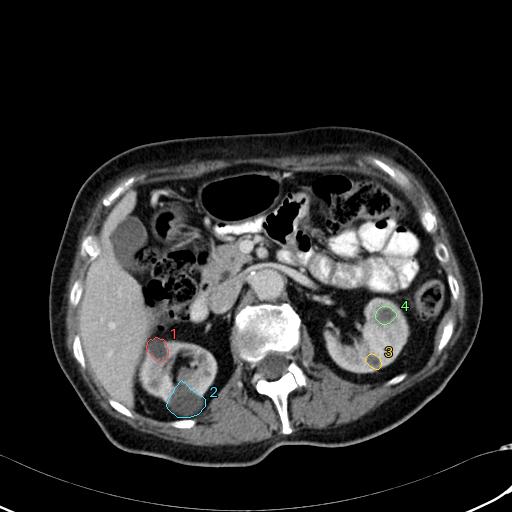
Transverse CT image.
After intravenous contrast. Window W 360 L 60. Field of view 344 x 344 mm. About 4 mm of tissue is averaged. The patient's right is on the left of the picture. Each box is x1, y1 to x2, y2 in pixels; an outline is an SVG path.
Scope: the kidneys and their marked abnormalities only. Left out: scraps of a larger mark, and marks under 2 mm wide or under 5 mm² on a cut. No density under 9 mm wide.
Right kidney tissue: outline M165 341H174L186 343L187 345L197 346L207 350L214 358L217 363V372L213 382L203 396L200 397L196 395L190 391L182 382L177 381L179 376V369L181 367L190 368L193 370H194L197 367V365L192 358L189 356H185L182 353H179L175 358L173 357L170 359V378L172 382H176L177 388L168 405L158 396L148 392L142 385L140 380V372L147 356V353L150 352L157 360L160 361L165 359L167 356V350L164 343Z, cut through its upper pole. Left kidney tissue: outline M376 298L386 299L393 303L405 318L408 327V339L405 347L399 356L383 369L379 368V360L374 356H370L367 359V361L372 366L379 369L376 372L357 373L354 371L347 370L337 364L328 353L326 348L325 335L328 334L336 339L341 340L344 343H351L357 339L361 340L364 335L370 330L369 323L371 319L366 309L367 304Z, cut through its mid portion.
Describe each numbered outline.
1. 1.6 x 1.2 cm focal abnormality of the right kidney, anterolateral part, attenuation near 10 HU, close to water in density.
2. Focal abnormality of the right kidney, posterior part, 2.4 x 2.3 cm, average density 15 HU, near water density.
3. The left kidney has a focal abnormality of 1.0 x 0.7 cm, posterior part.
4. Focal abnormality of the left kidney, anterolateral part, 1.2 x 1.0 cm, about 30 HU inside, lower than the kidney tissue beside it (about 115 HU).
Marked but not outlined on the picture:
Focal abnormality of the right kidney, at x1=150 y1=380 x2=159 y2=388; under 5 mm on this cut.
The right kidney has a focal abnormality of 0.7 x 0.4 cm, anteromedial part, at x1=197 y1=352 x2=206 y2=364.
Focal abnormality of the right kidney, at x1=204 y1=370 x2=212 y2=377; under 5 mm on this cut.